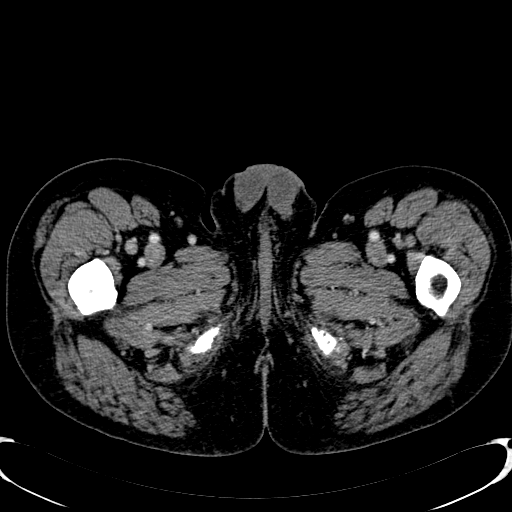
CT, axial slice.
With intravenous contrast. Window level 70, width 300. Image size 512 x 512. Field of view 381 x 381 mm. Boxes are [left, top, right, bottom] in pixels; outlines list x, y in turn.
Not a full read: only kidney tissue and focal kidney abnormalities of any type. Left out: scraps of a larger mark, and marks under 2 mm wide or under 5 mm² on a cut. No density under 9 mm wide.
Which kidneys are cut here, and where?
No kidney is on this slice, which lies about 25 cm below the level of the kidneys.
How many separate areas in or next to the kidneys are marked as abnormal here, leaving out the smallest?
None.